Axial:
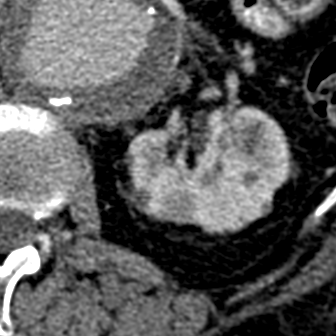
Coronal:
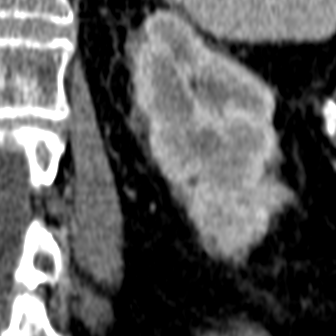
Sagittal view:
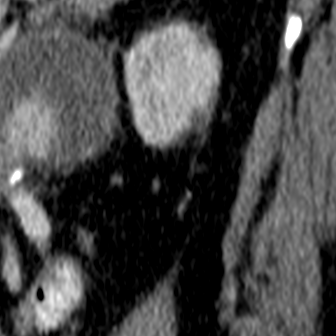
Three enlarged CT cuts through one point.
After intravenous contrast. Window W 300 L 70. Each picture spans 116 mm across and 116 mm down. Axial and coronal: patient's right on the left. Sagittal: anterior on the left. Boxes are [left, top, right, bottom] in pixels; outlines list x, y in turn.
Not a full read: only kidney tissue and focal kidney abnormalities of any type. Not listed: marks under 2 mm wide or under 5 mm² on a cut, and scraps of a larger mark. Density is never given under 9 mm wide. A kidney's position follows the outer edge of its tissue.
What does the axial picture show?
Left kidney [125, 105, 294, 234].
- 0.8 x 0.7 cm focal lesion of the left kidney, medial part, at [131, 185, 153, 210].
- Focal lesion of the left kidney, lateral part, 0.5 x 0.4 cm, at [241, 169, 260, 184].
- The left kidney has a focal lesion of 1.2 x 0.5 cm, anterolateral part, at [243, 120, 265, 156].
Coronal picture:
Left kidney tissue: [127, 6, 293, 263].
Focal lesion of the left kidney, medial part, 0.7 x 0.6 cm, at [131, 108, 153, 133].
Left renal focal lesion, at [186, 173, 201, 189]; smaller than 5 mm in this plane.
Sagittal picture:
Left kidney [120, 15, 223, 151].
0.8 x 0.6 cm focal lesion of the left kidney, posterior part, at [186, 107, 210, 133].
Axial [131, 185, 153, 210], coronal [131, 108, 153, 133] and sagittal [186, 107, 210, 133] show the same focal lesion: left kidney, medial part, at the junction of the interpolar region and upper pole, 6 x 7 x 8 mm (transverse x AP x craniocaudal).